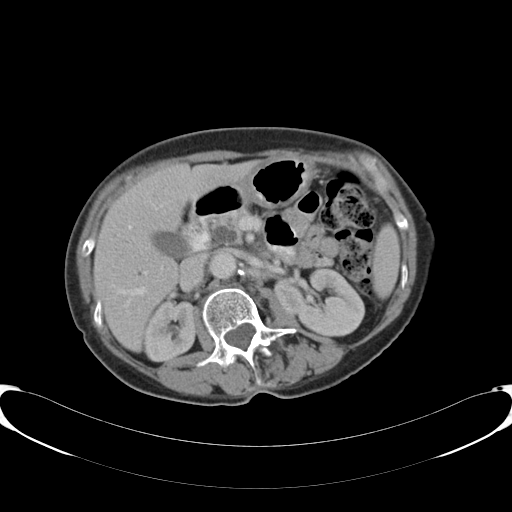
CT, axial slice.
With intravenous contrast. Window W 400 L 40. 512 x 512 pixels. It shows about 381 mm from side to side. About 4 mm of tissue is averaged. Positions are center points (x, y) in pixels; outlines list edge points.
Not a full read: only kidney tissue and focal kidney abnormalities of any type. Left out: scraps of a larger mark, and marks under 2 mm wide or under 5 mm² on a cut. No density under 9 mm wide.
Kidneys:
Right kidney tissue: outline (164, 302) (170, 302) (175, 307) (176, 307) (181, 302) (190, 303) (193, 306) (195, 339) (192, 347) (186, 352) (167, 361) (152, 362) (147, 357) (146, 354) (144, 334) (146, 327) (154, 312). Left kidney tissue: outline (318, 269) (331, 269) (341, 274) (363, 299) (365, 306) (364, 318) (358, 328) (347, 335) (325, 336) (308, 329) (300, 322) (298, 315) (291, 314) (282, 308) (276, 296) (275, 285) (279, 282) (287, 282) (297, 287) (301, 291) (304, 301) (303, 301) (309, 306) (317, 309) (323, 309) (326, 306) (325, 299) (331, 297) (332, 294) (325, 288) (322, 291) (317, 290) (311, 284) (310, 275) (315, 270); the slice crosses its mid portion.
No focal lesion is recorded in either kidney on this cut.